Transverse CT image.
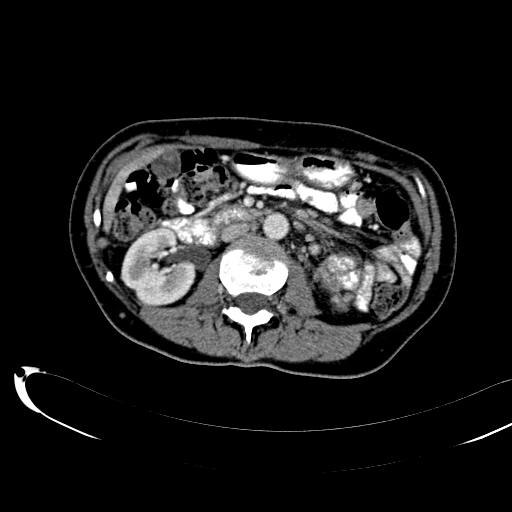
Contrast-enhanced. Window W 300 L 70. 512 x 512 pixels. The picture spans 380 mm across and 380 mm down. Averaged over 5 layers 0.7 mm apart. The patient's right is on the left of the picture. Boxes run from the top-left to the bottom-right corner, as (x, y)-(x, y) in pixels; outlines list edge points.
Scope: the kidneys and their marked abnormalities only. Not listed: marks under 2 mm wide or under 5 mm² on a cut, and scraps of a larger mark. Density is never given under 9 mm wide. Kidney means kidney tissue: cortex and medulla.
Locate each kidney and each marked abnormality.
The right renal parenchyma is at (119, 226)-(197, 307); the slice crosses its mid portion. The left renal parenchyma is at (329, 293)-(349, 312).
No focal abnormality is marked in either kidney on this image.